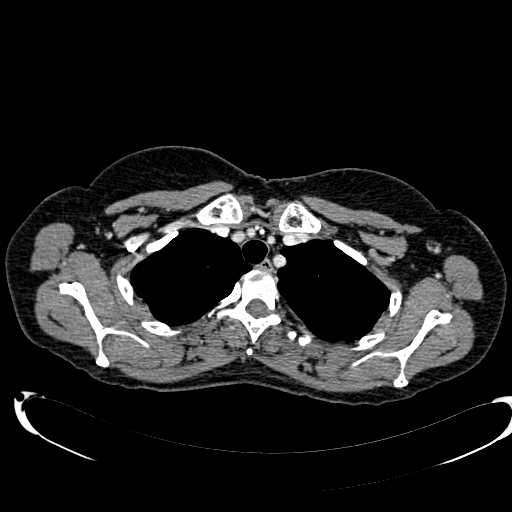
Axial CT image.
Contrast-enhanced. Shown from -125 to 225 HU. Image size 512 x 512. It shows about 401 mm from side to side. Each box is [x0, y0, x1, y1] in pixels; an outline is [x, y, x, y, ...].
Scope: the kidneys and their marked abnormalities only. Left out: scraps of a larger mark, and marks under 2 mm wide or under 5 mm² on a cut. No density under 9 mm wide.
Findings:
No kidney is on this slice, which lies roughly 24 cm above the level of the kidneys.